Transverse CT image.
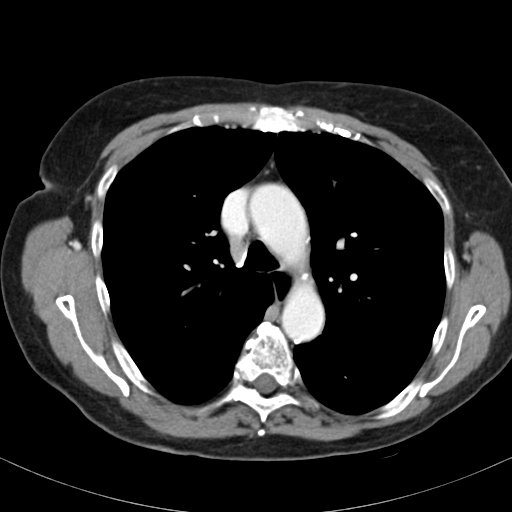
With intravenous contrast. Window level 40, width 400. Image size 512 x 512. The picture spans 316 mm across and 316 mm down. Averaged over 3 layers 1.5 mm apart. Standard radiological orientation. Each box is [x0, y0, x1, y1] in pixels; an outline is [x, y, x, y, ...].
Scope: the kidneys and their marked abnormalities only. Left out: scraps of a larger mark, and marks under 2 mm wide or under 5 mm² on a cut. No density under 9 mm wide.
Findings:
No kidney is on this slice, which lies about 11 cm above the level of the kidneys.